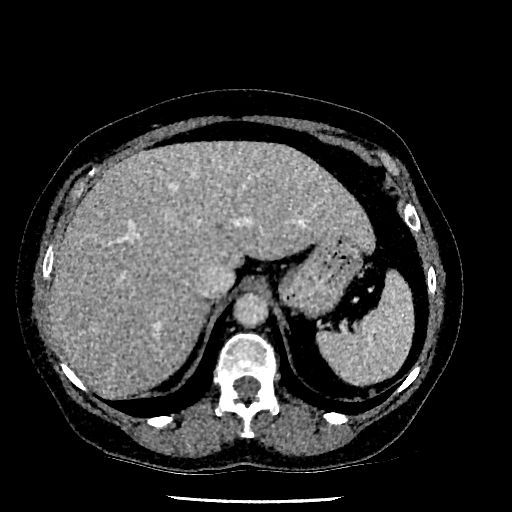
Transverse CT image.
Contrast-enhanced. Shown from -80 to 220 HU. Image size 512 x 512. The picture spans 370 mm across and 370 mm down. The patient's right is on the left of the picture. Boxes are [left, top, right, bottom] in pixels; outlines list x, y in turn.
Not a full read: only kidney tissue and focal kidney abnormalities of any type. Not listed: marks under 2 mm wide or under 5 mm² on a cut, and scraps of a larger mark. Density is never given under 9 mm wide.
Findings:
This slice is less than 3 cm above the level of the kidneys and shows no kidney.